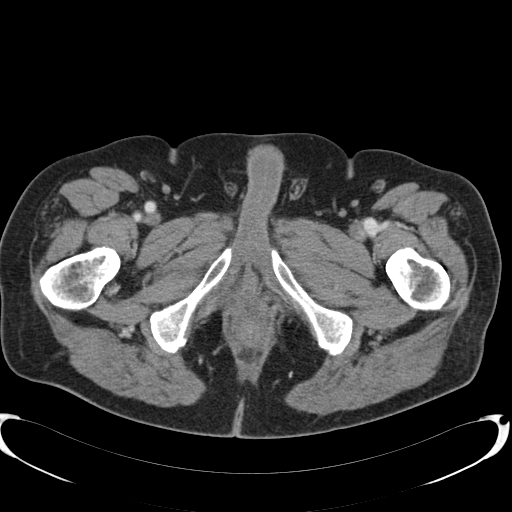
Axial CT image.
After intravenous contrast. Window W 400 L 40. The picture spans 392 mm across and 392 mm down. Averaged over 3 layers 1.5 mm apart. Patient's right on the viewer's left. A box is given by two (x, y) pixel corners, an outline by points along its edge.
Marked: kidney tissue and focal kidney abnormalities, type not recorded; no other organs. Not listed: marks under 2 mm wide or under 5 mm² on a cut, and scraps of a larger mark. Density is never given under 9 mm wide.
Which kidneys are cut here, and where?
The slice lies below the level of the kidneys, by roughly 19 cm; no kidney tissue is cut.
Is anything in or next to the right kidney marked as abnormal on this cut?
No.
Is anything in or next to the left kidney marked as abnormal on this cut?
No.